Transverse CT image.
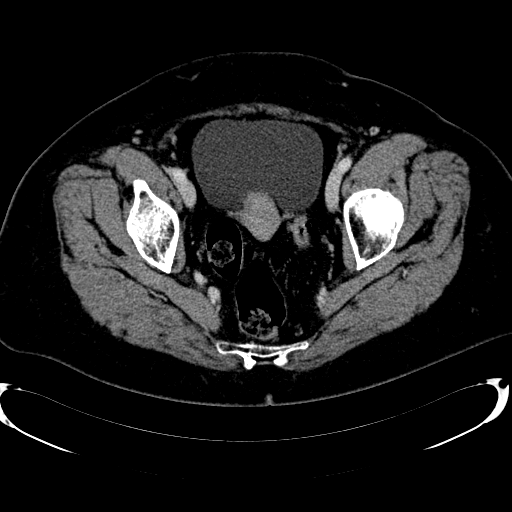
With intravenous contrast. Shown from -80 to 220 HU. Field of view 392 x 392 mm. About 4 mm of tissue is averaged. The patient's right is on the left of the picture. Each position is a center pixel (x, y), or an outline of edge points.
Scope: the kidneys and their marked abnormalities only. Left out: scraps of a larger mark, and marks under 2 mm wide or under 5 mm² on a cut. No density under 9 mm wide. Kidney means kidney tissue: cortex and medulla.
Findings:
No kidney is on this slice, which lies roughly 13 cm below the level of the kidneys.